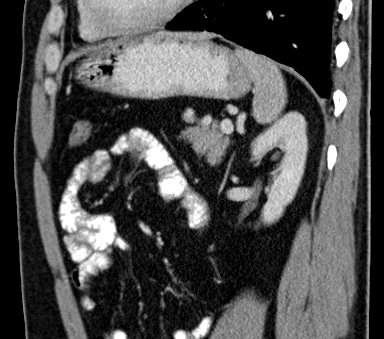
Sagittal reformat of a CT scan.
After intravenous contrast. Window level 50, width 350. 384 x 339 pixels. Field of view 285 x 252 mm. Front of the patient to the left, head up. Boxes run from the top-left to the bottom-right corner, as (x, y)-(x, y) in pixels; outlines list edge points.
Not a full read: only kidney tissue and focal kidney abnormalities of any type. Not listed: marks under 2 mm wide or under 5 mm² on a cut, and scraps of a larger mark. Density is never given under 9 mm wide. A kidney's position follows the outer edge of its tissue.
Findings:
Left kidney (250, 111)-(309, 226).
The left kidney shows no marked focal lesion here.